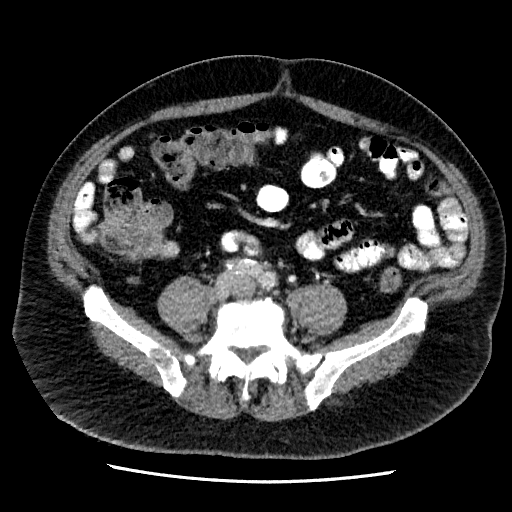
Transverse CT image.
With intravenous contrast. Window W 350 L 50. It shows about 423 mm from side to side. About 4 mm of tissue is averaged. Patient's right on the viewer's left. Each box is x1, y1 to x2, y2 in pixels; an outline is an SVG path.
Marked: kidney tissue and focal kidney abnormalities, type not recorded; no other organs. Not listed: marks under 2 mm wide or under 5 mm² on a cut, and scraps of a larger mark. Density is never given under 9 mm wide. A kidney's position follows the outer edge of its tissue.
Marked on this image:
This slice is less than 3 cm below the level of the kidneys and shows no kidney.